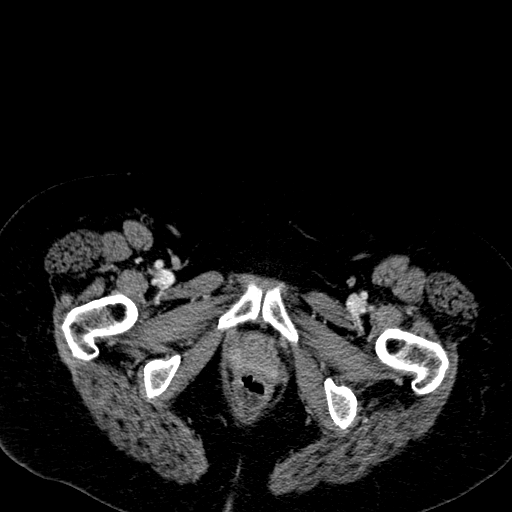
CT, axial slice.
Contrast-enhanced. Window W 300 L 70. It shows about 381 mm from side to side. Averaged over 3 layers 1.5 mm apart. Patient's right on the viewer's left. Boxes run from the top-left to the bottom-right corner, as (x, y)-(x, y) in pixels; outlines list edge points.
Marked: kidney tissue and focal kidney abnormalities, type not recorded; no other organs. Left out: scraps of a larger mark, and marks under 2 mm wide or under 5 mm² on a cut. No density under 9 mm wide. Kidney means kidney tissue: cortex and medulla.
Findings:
No kidney is on this slice, which lies about 18 cm below the level of the kidneys.